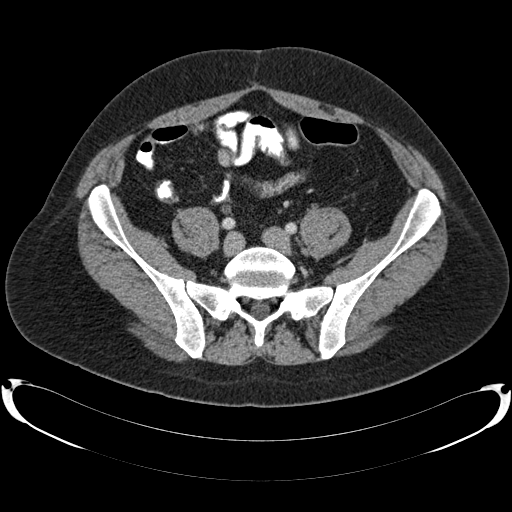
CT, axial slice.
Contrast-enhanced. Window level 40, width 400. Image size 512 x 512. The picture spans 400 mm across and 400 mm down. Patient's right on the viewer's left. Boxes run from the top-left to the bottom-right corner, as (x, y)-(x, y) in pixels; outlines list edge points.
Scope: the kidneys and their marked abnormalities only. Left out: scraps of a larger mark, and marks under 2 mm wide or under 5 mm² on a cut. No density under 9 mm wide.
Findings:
The slice lies below the level of the kidneys, by roughly 8 cm; no kidney tissue is cut.